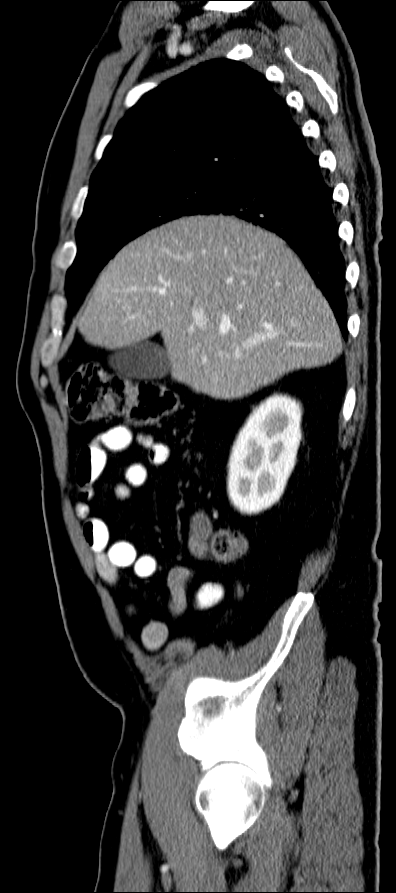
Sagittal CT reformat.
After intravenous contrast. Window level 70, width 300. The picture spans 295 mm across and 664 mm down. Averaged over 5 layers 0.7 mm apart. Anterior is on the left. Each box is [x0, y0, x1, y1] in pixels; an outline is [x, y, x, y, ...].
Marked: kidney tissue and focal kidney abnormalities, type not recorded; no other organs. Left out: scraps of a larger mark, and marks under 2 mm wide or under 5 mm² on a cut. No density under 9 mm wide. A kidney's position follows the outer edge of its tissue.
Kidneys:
The right renal parenchyma is at [226, 394, 303, 515].
The right kidney shows no marked focal abnormality here.